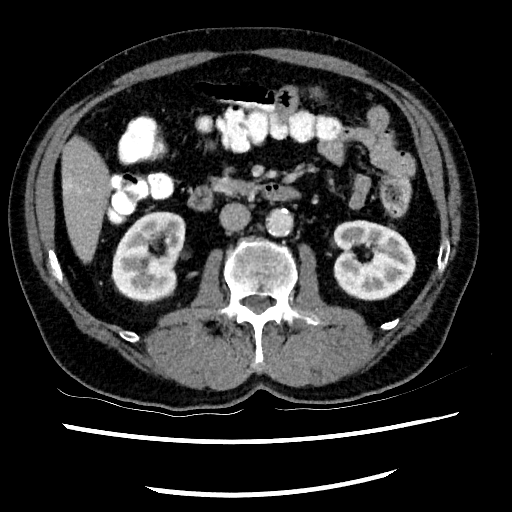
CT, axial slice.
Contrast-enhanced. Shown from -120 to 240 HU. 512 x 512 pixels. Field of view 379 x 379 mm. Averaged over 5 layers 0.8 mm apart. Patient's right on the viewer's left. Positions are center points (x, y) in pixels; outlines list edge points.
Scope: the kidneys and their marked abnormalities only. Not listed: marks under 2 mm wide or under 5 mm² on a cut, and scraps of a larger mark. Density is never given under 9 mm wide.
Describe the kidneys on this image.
Right kidney tissue: outline (155, 212) (170, 212) (180, 216) (184, 220) (184, 243) (182, 244) (181, 249) (178, 251) (178, 257) (173, 267) (174, 275) (176, 276) (176, 286) (174, 287) (172, 295) (163, 297) (162, 299) (153, 301) (140, 301) (131, 299) (130, 297) (120, 292) (118, 287) (116, 286) (115, 281) (112, 278) (113, 258) (115, 257) (116, 250) (118, 249) (120, 240) (122, 239) (124, 234) (143, 216). Left kidney tissue: outline (355, 220) (365, 220) (366, 222) (370, 223) (381, 224) (382, 226) (388, 227) (391, 230) (396, 231) (398, 234) (400, 234) (407, 240) (408, 245) (411, 247) (413, 256) (415, 257) (415, 270) (413, 271) (412, 276) (407, 282) (407, 284) (402, 286) (397, 292) (386, 297) (385, 299) (359, 299) (358, 297) (350, 295) (345, 290) (340, 288) (338, 282) (336, 281) (334, 266) (336, 259) (343, 252) (343, 251) (336, 245) (334, 238) (335, 230) (339, 224) (346, 222) (354, 222).
No focal abnormality is marked in either kidney on this image.